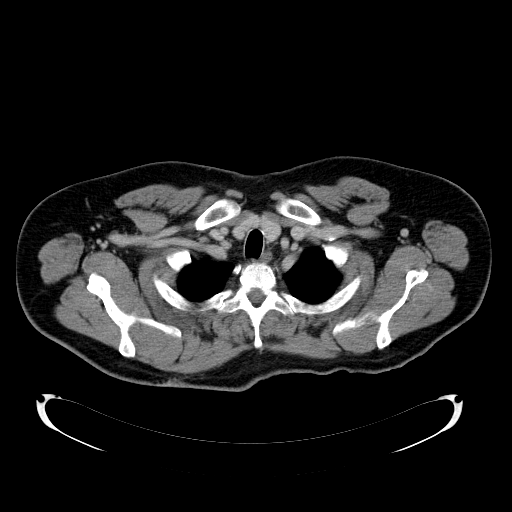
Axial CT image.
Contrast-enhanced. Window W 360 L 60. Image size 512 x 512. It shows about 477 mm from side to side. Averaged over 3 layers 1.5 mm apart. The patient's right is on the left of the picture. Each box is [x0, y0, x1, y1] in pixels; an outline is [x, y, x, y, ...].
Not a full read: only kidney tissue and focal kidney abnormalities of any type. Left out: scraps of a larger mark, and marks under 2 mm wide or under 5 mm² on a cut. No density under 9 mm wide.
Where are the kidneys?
The slice lies above the level of the kidneys, by about 24 cm; no kidney tissue is cut.
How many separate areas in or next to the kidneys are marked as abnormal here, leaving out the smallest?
None.